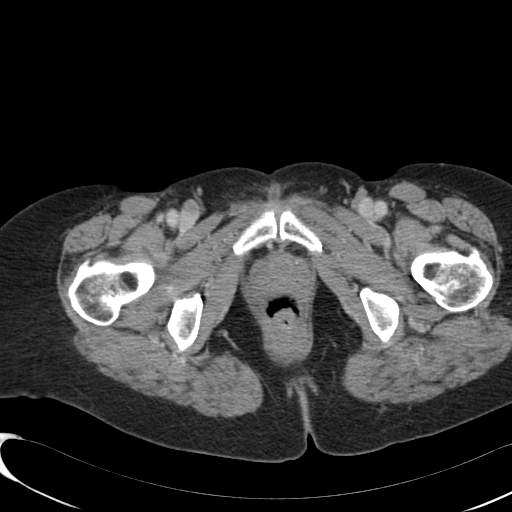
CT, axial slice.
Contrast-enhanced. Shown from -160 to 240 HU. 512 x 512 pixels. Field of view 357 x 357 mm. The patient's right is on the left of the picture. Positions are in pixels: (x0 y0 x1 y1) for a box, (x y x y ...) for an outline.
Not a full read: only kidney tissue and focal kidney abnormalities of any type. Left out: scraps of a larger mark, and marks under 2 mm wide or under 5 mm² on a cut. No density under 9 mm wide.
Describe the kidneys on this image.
No kidney is on this slice, which lies roughly 19 cm below the level of the kidneys.